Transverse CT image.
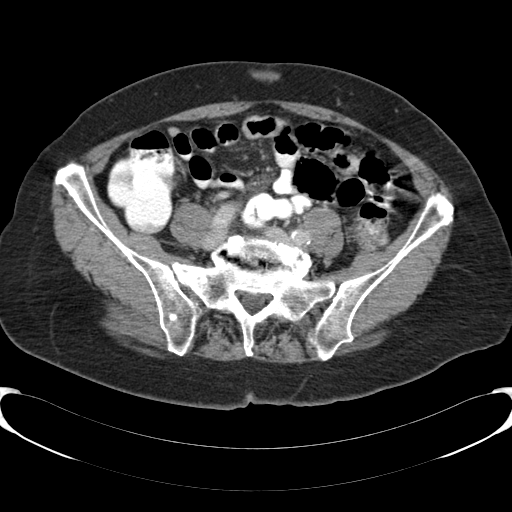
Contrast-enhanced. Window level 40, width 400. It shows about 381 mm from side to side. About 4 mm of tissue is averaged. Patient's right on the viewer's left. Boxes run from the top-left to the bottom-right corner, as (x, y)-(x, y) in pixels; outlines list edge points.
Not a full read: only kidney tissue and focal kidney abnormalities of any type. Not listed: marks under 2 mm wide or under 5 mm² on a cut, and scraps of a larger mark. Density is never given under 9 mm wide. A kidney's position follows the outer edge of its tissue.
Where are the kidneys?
This slice is roughly 3 cm below the level of the kidneys and shows no kidney.
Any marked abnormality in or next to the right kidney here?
No.
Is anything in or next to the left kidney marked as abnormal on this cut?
No.